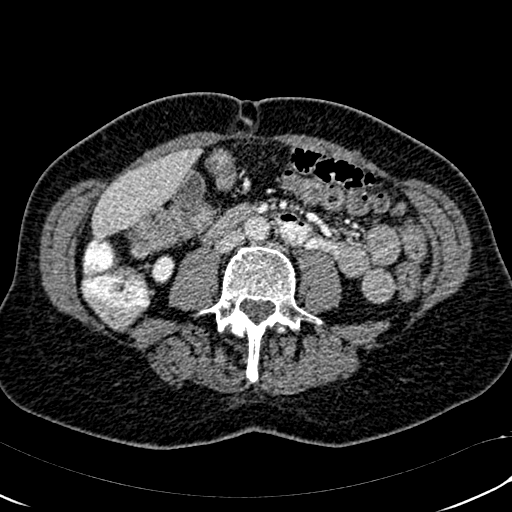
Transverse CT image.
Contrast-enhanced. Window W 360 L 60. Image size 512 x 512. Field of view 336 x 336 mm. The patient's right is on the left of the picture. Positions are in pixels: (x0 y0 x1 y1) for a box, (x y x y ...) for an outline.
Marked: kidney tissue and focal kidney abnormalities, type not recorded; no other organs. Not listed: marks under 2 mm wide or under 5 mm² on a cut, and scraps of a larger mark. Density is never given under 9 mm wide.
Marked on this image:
The right renal parenchyma is at (151 254 175 285), at the level of its lower pole. The left kidney ends at about this level.
No focal abnormality is marked in the right kidney on this image.